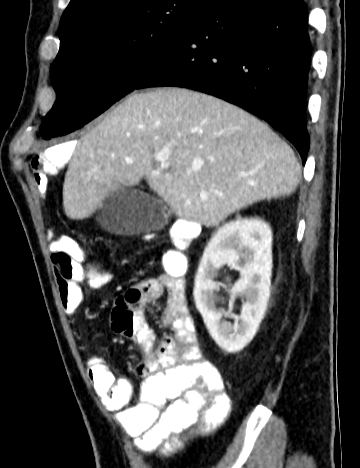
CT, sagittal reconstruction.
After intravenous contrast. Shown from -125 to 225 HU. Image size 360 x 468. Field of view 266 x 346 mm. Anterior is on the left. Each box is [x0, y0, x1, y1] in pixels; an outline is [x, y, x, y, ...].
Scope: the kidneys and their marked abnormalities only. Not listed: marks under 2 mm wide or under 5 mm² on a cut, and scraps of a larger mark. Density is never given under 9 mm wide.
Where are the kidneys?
Right kidney tissue: [192, 217, 275, 355].
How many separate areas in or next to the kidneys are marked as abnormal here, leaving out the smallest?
One.
The right kidney has a focal abnormality of 7 x 7 mm, at [236, 258, 248, 269].